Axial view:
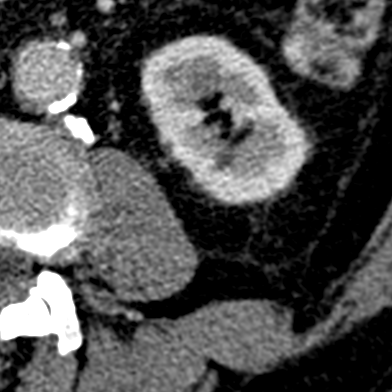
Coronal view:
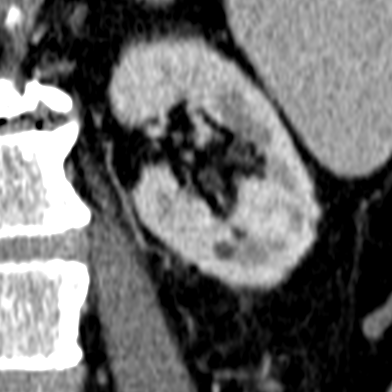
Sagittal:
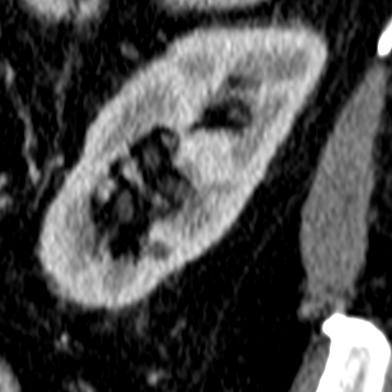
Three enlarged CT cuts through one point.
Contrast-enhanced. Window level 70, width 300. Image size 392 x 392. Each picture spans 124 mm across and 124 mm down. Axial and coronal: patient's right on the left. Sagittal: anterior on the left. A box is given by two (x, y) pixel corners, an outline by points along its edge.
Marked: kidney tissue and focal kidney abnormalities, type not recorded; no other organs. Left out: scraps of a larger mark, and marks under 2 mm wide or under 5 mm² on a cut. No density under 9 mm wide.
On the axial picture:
Left kidney (139, 32)-(313, 209), at the level of its lower pole.
[{"finding": "focal abnormality", "kidney": "left", "site": "posterior part", "size": "6 x 5 mm", "location": "(213, 152)-(237, 169)"}]
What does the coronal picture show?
The left renal parenchyma is at (105, 34)-(324, 296).
[{"finding": "focal abnormality", "kidney": "left", "site": "lower pole", "size": "6 x 6 mm", "location": "(213, 241)-(236, 263)"}]
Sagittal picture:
Left kidney (36, 20)-(330, 317).
[{"finding": "focal abnormality", "kidney": "left", "site": "lower pole", "size": "7 x 4 mm", "location": "(149, 240)-(170, 263)"}]
Axial (213, 152)-(237, 169), coronal (213, 241)-(236, 263) and sagittal (149, 240)-(170, 263) show the same focal abnormality: left kidney, posterior lower pole, transverse 6 mm, AP 5 mm, craniocaudal 6 mm.